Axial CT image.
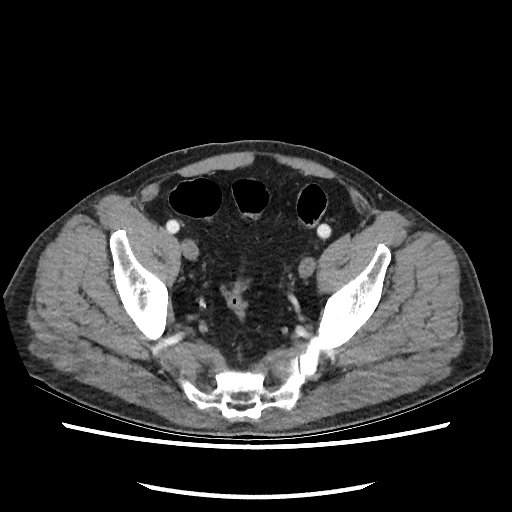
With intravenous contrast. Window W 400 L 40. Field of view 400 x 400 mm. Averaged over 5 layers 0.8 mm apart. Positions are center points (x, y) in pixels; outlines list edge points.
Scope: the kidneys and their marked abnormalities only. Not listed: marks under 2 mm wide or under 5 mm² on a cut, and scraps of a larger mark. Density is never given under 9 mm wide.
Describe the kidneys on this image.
The slice lies below the level of the kidneys, by roughly 13 cm; no kidney tissue is cut.